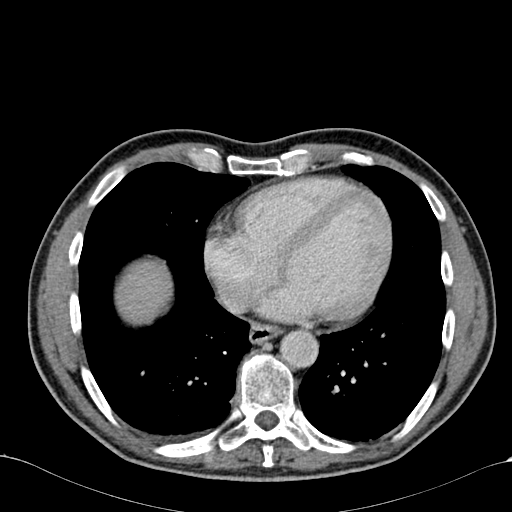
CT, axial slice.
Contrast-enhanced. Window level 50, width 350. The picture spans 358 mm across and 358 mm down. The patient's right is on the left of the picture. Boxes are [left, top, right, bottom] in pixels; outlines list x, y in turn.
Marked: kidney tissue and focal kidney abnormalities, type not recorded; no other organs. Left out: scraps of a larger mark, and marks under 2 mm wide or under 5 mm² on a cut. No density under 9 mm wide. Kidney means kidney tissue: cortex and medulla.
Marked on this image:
No kidney is on this slice, which lies about 9 cm above the level of the kidney.